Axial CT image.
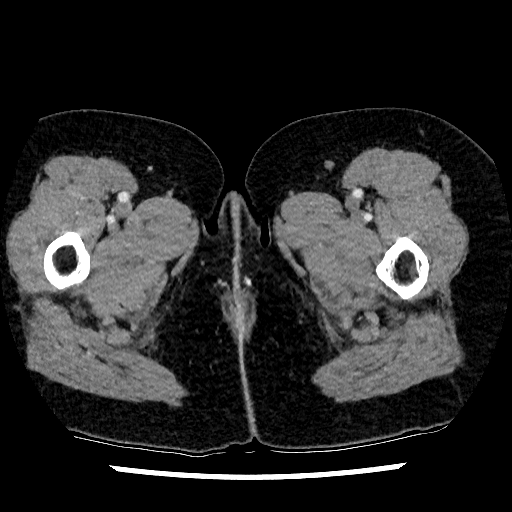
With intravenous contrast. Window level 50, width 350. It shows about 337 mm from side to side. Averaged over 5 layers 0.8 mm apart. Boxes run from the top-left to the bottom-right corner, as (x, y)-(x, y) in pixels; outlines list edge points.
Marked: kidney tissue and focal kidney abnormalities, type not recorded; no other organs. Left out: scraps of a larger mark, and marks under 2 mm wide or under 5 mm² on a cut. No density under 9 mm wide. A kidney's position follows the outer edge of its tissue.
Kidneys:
No kidney is on this slice, which lies about 25 cm below the level of the kidneys.